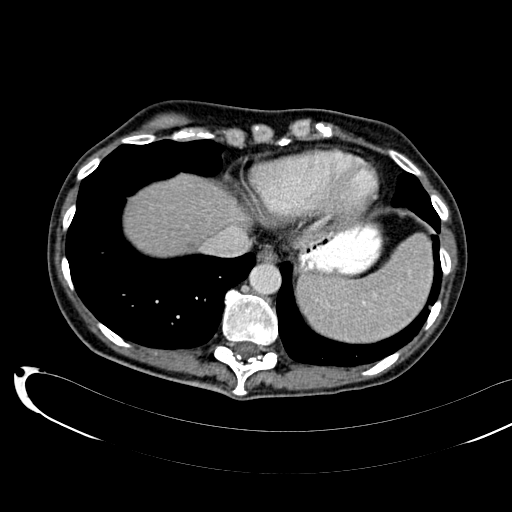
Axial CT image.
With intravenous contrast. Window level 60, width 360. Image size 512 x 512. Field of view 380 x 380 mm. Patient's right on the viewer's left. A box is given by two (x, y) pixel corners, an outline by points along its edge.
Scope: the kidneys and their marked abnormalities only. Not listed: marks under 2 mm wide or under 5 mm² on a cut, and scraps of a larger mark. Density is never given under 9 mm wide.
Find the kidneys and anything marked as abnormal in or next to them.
No kidney is on this slice, which lies less than 3 cm above the level of the kidneys.